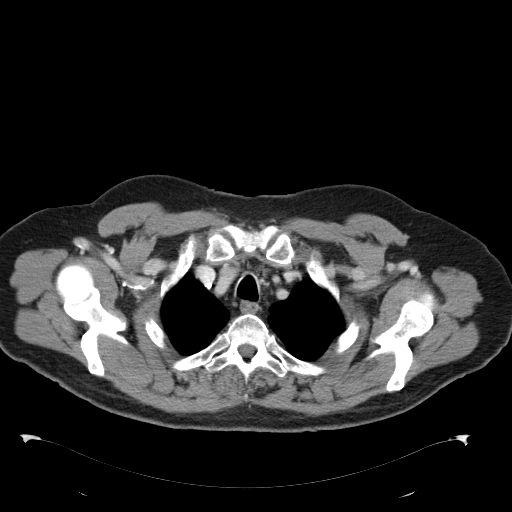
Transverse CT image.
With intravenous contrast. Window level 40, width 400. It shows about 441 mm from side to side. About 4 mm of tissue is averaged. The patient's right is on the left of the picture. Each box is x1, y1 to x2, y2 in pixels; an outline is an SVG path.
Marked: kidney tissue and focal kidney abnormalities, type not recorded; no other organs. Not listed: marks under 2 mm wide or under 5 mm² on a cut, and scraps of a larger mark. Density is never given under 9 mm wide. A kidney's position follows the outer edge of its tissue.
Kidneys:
This slice is roughly 22 cm above the level of the kidneys and shows no kidney.